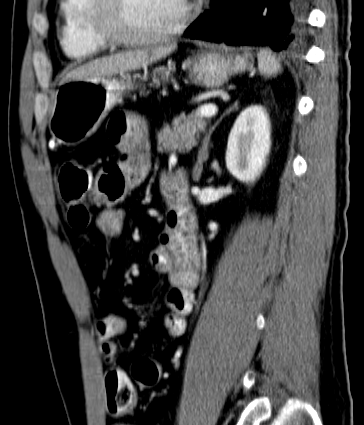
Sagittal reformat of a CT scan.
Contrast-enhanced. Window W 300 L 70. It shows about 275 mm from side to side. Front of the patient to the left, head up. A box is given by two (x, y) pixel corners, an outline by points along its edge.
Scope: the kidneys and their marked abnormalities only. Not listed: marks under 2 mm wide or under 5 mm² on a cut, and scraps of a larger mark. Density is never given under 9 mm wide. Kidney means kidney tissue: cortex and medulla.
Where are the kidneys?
Left kidney tissue: (224, 102)-(273, 186).
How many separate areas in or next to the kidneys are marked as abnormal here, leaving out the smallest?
None to list on this cut.